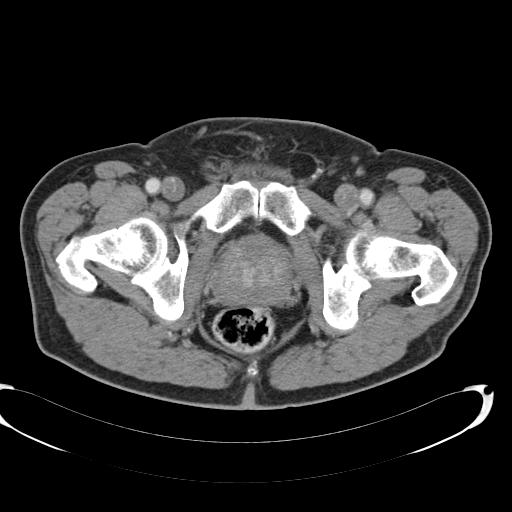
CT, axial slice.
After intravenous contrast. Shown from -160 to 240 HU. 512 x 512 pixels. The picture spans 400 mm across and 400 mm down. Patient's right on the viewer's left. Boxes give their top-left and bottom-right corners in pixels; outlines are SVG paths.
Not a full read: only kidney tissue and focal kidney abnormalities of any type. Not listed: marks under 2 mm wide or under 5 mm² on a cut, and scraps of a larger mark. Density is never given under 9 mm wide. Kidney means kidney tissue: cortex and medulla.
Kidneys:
This slice is roughly 18 cm below the level of the kidney and shows no kidney.